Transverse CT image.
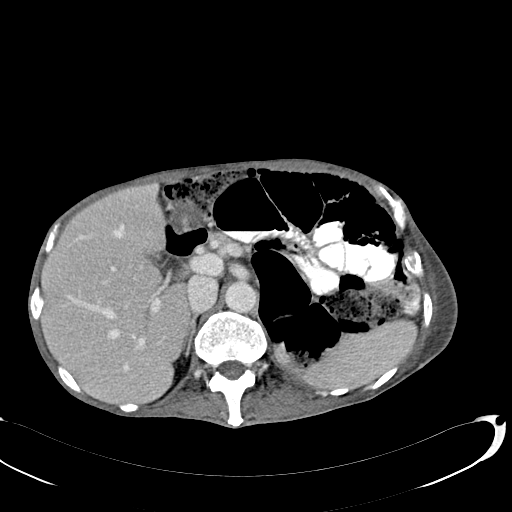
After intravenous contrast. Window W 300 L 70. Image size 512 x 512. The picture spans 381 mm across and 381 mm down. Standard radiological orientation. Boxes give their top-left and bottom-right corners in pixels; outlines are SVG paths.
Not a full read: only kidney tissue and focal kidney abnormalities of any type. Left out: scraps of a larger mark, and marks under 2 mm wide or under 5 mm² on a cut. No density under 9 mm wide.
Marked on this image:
This slice is less than 3 cm above the level of the kidney and shows no kidney.